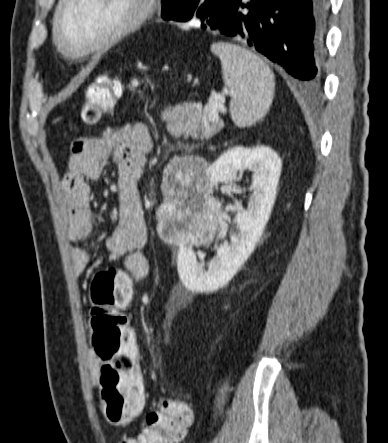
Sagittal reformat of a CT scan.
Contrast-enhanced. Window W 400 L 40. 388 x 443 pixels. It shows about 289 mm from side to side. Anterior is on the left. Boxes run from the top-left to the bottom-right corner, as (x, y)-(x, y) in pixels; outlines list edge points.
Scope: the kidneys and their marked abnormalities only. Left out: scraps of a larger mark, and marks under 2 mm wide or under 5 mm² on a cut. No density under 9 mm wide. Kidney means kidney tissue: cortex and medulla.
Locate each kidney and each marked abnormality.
Left kidney tissue: outline (239, 145) (243, 147) (271, 147) (282, 160) (281, 175) (279, 177) (276, 196) (272, 209) (272, 215) (267, 219) (267, 222) (256, 248) (252, 251) (246, 262) (237, 271) (235, 276) (217, 292) (191, 292) (178, 276) (179, 269) (177, 264) (177, 257) (179, 246) (195, 246) (194, 252) (196, 257) (199, 260) (202, 258) (200, 260) (202, 262) (210, 262) (216, 251) (216, 245) (228, 244) (236, 235) (239, 230) (235, 222) (235, 210) (238, 207) (243, 208) (246, 206) (248, 204) (251, 194) (255, 191) (251, 189) (253, 174) (247, 169) (241, 169) (235, 176) (234, 181) (221, 183) (215, 186) (213, 184) (208, 183) (211, 175) (207, 171) (208, 167) (212, 165) (232, 147) (237, 147).
| Finding | Site and notes | Size | Density | Location |
|---|---|---|---|---|
| focal abnormality, left kidney | anterior part | 76 mm | mean about 80 HU, hypodense to the adjacent parenchyma (150 HU) | outline (175, 155) (180, 157) (182, 157) (184, 155) (201, 155) (207, 163) (211, 164) (207, 170) (212, 174) (208, 182) (217, 187) (211, 189) (212, 192) (214, 196) (218, 198) (222, 207) (220, 211) (221, 213) (228, 225) (222, 226) (216, 233) (214, 240) (209, 244) (203, 244) (201, 246) (180, 246) (178, 248) (179, 249) (177, 254) (169, 250) (167, 245) (157, 234) (156, 228) (158, 223) (155, 217) (157, 208) (164, 200) (162, 181) (165, 169) (169, 161) |